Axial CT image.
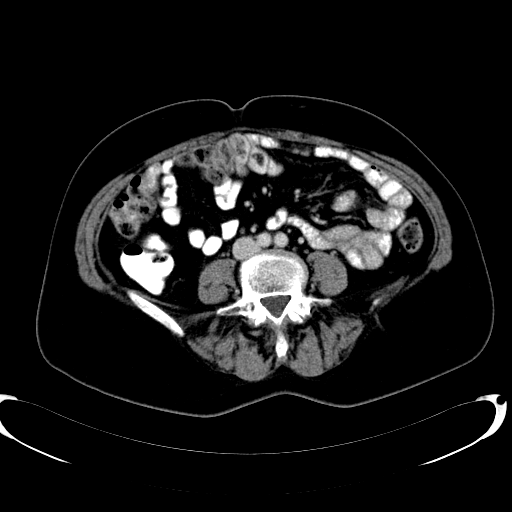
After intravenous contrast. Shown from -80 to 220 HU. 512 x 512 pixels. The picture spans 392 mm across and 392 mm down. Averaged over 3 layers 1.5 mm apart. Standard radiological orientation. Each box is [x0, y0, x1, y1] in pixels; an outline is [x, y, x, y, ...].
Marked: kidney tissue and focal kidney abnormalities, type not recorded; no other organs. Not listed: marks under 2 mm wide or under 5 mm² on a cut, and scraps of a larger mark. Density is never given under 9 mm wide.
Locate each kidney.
This slice is less than 3 cm below the level of the kidneys and shows no kidney.
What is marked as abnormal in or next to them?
None.